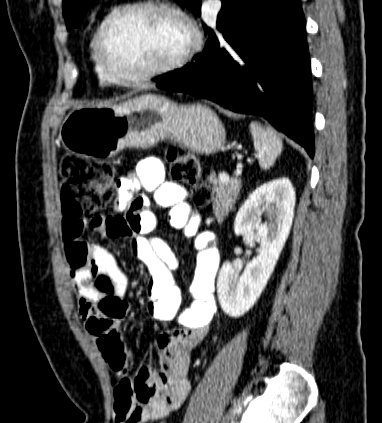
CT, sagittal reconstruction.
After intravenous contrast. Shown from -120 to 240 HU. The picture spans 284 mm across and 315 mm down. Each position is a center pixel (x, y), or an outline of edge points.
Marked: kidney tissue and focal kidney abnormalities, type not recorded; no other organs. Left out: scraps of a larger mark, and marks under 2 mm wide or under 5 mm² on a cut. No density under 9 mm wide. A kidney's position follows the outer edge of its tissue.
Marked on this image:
Left kidney tissue: outline (276, 177) (287, 177) (292, 183) (293, 188) (295, 190) (295, 211) (293, 213) (292, 226) (289, 231) (288, 238) (285, 241) (283, 249) (279, 255) (275, 268) (272, 271) (272, 274) (268, 279) (268, 282) (265, 285) (264, 290) (253, 306) (245, 314) (232, 318) (222, 310) (219, 304) (217, 294) (217, 280) (219, 270) (224, 264) (230, 262) (234, 270) (243, 272) (250, 260) (260, 252) (259, 237) (256, 233) (255, 232) (253, 236) (238, 236) (234, 233) (234, 222) (236, 220) (238, 210) (241, 208) (242, 204) (249, 197) (250, 194) (258, 186) (267, 181) (271, 181).
No focal lesion is recorded in the left kidney on this cut.